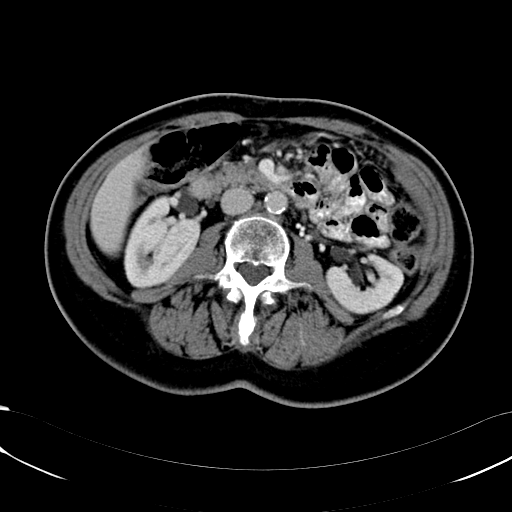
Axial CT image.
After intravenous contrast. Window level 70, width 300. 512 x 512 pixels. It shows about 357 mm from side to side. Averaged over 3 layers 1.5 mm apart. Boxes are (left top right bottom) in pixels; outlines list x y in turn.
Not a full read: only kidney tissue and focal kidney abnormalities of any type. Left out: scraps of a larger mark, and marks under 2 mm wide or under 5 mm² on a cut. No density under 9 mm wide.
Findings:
Right kidney (123 194 203 289); the slice crosses its mid portion. Left kidney tissue: (325 253 405 316), at the level of its mid portion.
No focal abnormality is marked in either kidney on this image.